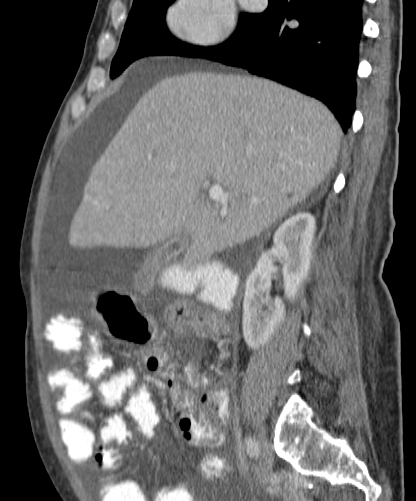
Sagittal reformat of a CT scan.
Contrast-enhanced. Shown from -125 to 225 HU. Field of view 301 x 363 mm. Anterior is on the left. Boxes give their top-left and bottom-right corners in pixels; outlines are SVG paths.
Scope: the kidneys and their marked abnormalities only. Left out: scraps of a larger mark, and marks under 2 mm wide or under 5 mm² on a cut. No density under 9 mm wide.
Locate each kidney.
Right kidney tissue: outline M299 209H306L316 219V232L314 236V254L309 275L306 280L302 283L295 296L288 298L285 295L283 273L280 270V266L277 263L275 264L276 271L274 273L272 282L271 296L280 297L284 300V314L274 331L271 340L267 345L259 350H251L244 339L243 332L244 296L248 276L264 251H272L275 249L276 248L273 243L274 234L283 222Z.
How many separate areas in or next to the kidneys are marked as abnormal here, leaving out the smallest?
None.
The right kidney shows no marked lesion here.